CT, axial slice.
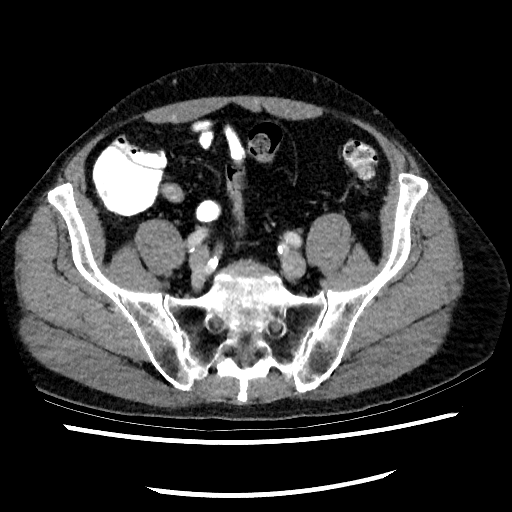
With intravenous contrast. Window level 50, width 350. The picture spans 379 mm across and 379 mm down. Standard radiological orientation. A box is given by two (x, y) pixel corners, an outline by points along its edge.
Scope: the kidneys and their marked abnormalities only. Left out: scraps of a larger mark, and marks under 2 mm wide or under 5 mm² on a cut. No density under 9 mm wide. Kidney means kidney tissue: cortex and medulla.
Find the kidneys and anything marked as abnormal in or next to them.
The slice lies below the level of the kidneys, by roughly 10 cm; no kidney tissue is cut.